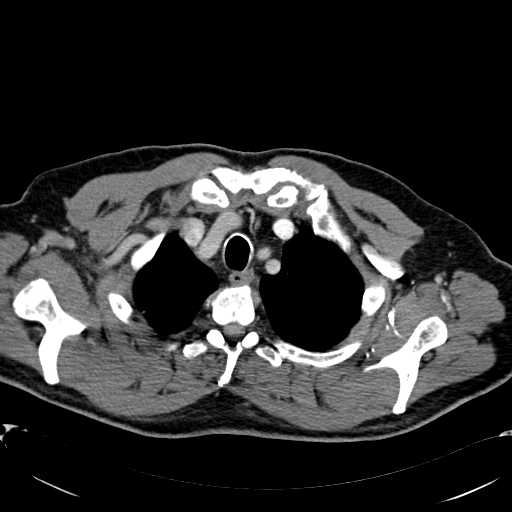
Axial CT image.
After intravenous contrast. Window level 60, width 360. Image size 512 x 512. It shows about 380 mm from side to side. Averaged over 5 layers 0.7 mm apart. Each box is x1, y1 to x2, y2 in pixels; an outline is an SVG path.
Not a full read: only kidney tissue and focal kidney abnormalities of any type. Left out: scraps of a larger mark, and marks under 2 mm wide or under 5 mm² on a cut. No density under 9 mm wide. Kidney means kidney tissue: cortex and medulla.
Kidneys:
The slice lies above the level of the kidney, by about 26 cm; no kidney tissue is cut.